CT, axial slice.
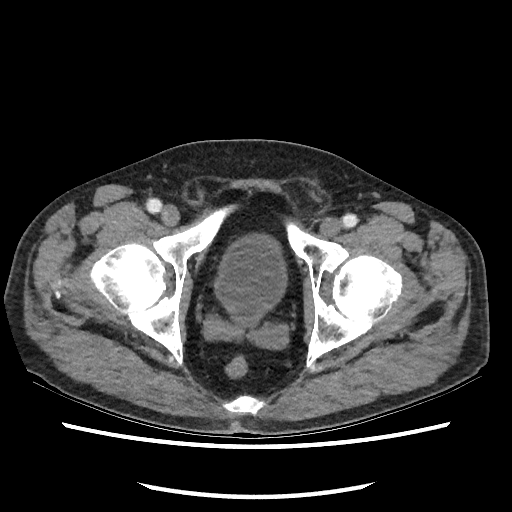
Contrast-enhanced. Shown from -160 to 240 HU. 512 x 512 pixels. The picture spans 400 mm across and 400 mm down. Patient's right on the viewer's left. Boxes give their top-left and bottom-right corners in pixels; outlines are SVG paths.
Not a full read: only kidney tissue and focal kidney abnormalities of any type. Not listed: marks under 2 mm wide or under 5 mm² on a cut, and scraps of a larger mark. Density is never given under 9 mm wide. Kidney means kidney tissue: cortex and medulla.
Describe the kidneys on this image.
No kidney is on this slice, which lies roughly 18 cm below the level of the kidneys.